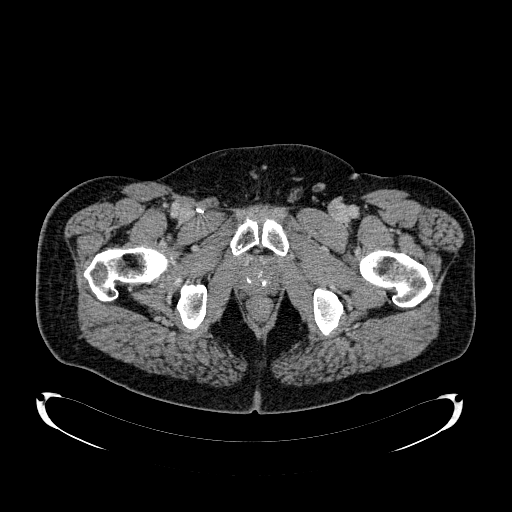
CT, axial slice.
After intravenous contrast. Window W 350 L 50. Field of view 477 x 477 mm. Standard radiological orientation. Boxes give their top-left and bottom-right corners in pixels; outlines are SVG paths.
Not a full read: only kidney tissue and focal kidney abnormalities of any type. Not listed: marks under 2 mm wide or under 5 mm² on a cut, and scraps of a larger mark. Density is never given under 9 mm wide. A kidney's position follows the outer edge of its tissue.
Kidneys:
This slice is roughly 23 cm below the level of the kidneys and shows no kidney.